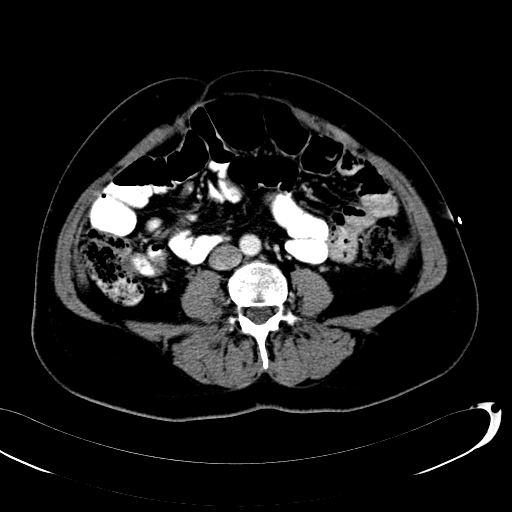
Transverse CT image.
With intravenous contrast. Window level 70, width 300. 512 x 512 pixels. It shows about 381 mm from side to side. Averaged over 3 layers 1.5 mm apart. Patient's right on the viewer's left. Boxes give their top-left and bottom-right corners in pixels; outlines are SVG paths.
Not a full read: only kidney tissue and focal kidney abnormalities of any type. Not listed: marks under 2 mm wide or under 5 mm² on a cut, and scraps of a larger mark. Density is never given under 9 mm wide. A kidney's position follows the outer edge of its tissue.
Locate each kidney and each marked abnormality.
The slice lies below the level of the kidneys, by less than 3 cm; no kidney tissue is cut.